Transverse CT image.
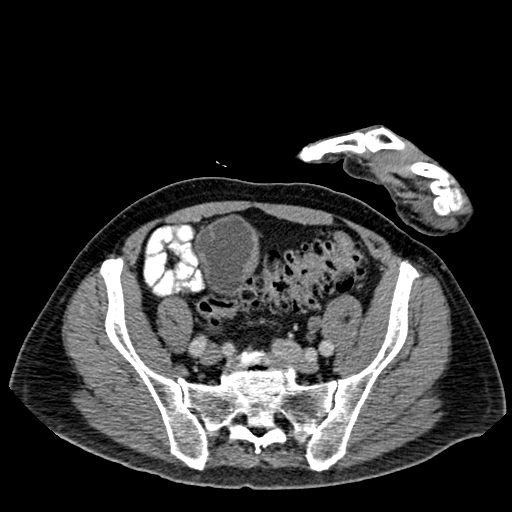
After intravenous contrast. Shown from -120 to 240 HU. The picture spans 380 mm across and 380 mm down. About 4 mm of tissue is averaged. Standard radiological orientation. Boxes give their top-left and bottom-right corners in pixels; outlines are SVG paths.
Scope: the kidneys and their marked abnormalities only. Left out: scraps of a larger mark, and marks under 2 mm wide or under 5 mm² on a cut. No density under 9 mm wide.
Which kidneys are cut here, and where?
The slice lies below the level of the kidney, by roughly 7 cm; no kidney tissue is cut.
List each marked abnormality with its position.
None.